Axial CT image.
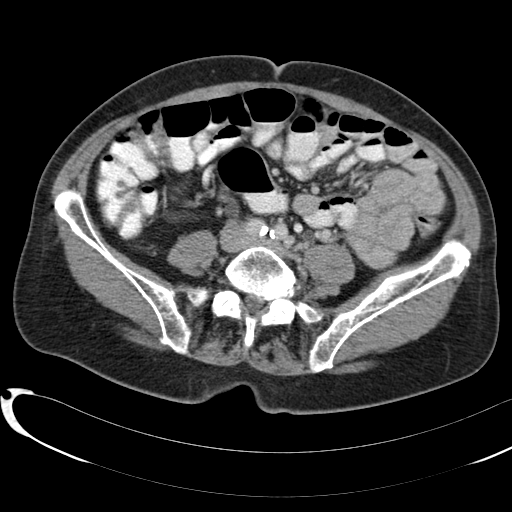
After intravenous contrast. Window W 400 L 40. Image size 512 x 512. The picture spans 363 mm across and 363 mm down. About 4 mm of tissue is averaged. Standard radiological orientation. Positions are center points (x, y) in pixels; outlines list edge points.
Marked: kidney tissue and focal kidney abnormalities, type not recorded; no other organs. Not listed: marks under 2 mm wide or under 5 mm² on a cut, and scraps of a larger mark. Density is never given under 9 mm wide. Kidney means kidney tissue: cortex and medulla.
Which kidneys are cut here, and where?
This slice is less than 3 cm below the level of the kidneys and shows no kidney.
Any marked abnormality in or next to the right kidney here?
No.
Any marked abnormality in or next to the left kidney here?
No.